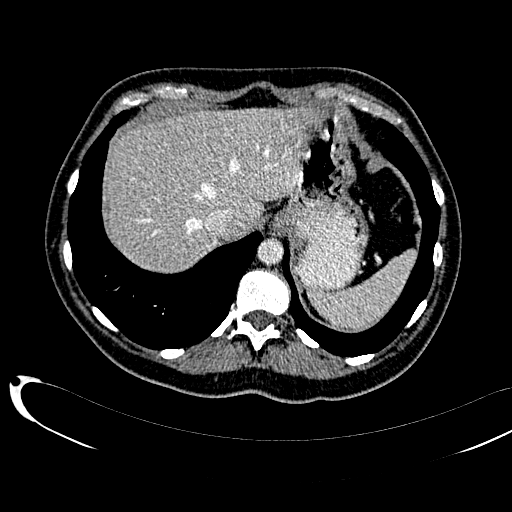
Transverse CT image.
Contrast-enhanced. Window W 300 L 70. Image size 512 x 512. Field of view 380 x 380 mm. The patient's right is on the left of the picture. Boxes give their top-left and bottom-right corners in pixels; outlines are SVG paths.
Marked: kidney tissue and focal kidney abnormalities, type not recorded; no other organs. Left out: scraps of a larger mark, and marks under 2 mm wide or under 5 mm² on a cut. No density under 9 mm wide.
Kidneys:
This slice is less than 3 cm above the level of the kidneys and shows no kidney.